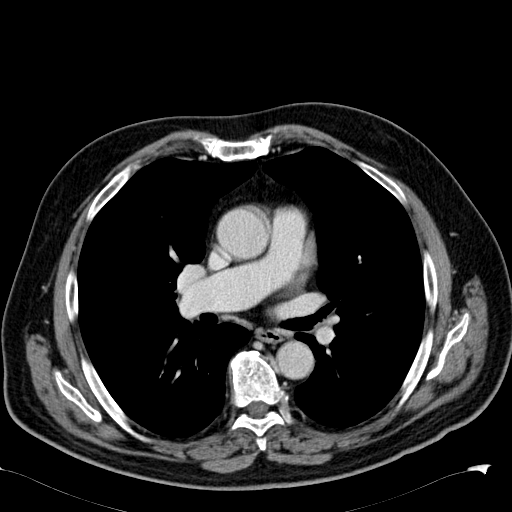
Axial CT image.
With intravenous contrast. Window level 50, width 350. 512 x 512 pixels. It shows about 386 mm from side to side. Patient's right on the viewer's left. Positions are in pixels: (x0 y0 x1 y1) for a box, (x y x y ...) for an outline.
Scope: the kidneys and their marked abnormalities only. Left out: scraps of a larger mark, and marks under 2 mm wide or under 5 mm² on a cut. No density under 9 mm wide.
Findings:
The slice lies above the level of the kidney, by roughly 18 cm; no kidney tissue is cut.